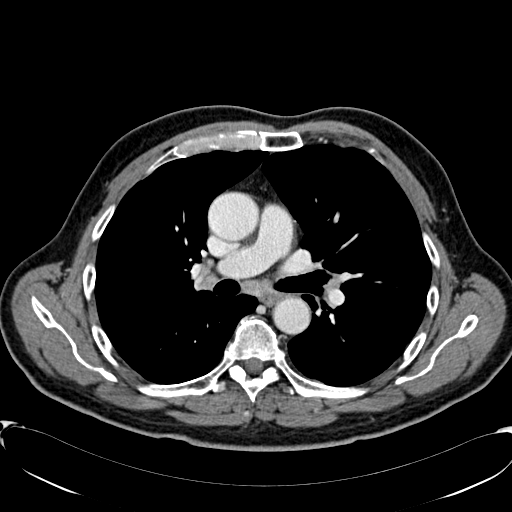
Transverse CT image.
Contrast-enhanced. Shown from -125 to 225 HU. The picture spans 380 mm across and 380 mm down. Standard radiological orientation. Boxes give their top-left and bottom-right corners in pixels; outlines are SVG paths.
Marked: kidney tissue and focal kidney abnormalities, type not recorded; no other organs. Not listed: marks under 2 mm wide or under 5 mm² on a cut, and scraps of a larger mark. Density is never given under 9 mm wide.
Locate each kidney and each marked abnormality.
The slice lies above the level of the kidney, by roughly 15 cm; no kidney tissue is cut.